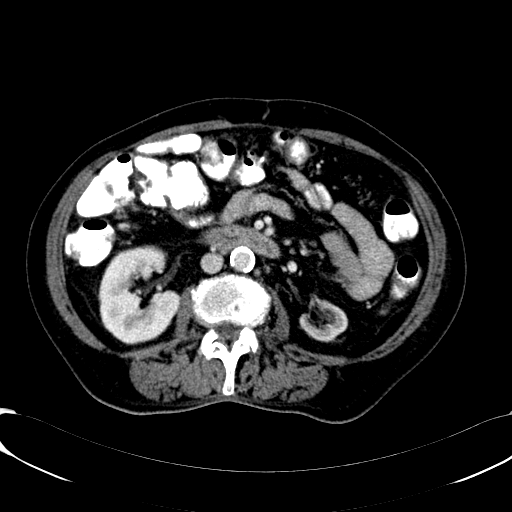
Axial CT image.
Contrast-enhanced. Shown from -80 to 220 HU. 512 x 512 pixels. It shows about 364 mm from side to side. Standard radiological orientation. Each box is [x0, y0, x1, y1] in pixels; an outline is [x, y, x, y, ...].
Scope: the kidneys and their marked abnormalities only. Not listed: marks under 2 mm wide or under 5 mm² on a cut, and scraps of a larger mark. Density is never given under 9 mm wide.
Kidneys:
The right renal parenchyma is at [98, 247, 181, 345], cut through its interpolar region. Left kidney tissue: [298, 299, 350, 343].
No lesion is recorded in either kidney on this cut.